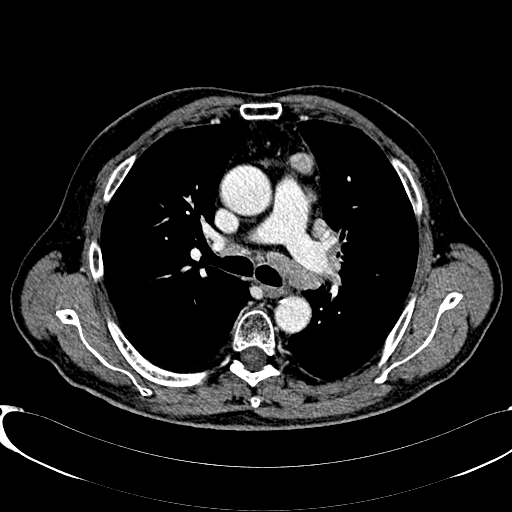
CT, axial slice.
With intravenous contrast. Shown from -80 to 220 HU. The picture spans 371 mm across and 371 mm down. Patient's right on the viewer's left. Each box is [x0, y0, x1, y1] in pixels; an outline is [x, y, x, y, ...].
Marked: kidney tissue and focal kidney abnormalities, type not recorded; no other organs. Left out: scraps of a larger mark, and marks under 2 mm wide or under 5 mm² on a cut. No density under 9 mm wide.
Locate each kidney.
The slice lies above the level of the kidneys, by roughly 15 cm; no kidney tissue is cut.
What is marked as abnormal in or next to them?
None.